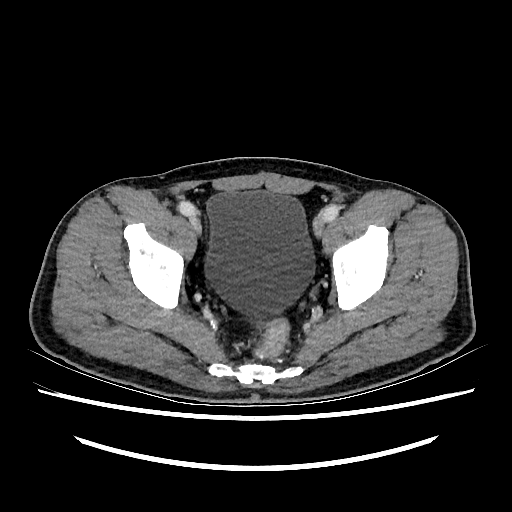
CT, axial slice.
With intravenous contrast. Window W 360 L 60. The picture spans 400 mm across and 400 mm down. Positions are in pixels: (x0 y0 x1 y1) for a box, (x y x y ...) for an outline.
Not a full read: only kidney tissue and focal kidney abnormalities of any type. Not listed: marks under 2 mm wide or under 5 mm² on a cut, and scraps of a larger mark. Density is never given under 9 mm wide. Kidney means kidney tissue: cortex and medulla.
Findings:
No kidney is on this slice, which lies roughly 14 cm below the level of the kidneys.